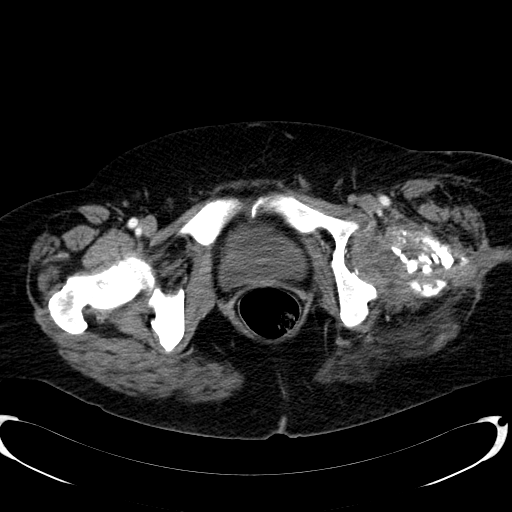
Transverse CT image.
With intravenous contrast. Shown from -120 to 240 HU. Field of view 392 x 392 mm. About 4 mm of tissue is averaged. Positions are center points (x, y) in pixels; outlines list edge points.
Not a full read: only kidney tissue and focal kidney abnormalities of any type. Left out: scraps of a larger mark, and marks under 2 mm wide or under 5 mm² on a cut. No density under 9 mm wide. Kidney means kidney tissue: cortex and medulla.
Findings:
The slice lies below the level of the kidneys, by roughly 21 cm; no kidney tissue is cut.